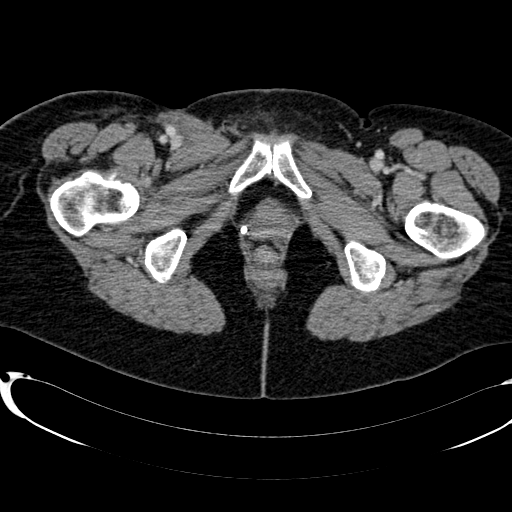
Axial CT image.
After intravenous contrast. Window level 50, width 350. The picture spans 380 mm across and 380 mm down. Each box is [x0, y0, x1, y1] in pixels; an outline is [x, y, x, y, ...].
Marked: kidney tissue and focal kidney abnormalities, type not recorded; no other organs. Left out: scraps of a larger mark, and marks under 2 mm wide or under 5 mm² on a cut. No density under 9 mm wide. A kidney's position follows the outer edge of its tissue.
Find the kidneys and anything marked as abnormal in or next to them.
This slice is roughly 17 cm below the level of the kidneys and shows no kidney.